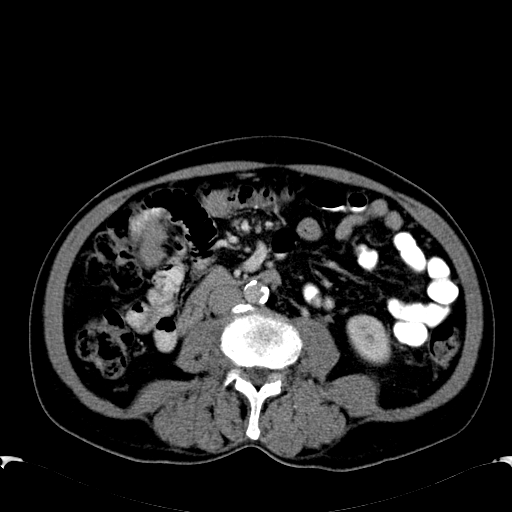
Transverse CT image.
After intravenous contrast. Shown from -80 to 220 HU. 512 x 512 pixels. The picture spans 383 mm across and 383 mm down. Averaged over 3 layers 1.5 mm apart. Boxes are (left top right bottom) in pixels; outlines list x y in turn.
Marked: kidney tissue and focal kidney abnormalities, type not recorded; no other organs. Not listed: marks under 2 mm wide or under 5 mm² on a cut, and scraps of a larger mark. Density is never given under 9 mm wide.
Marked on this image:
The right kidney is not seen on this cut. Left kidney tissue: (344 313 392 367), at the level of its lower pole.
No abnormality is recorded in the left kidney on this cut.